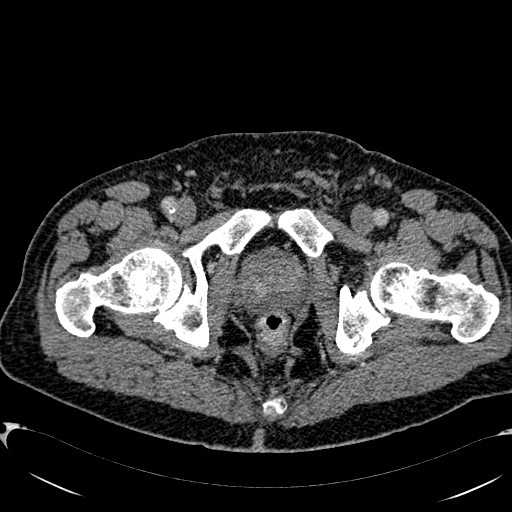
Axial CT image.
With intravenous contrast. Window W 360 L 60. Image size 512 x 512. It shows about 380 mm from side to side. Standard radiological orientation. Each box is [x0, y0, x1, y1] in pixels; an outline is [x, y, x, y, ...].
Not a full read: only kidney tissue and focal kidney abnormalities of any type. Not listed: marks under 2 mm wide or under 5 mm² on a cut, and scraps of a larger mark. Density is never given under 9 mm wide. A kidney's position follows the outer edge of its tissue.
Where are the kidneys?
No kidney is on this slice, which lies roughly 20 cm below the level of the kidney.
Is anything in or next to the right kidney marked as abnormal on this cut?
No.
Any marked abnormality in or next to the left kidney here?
No.